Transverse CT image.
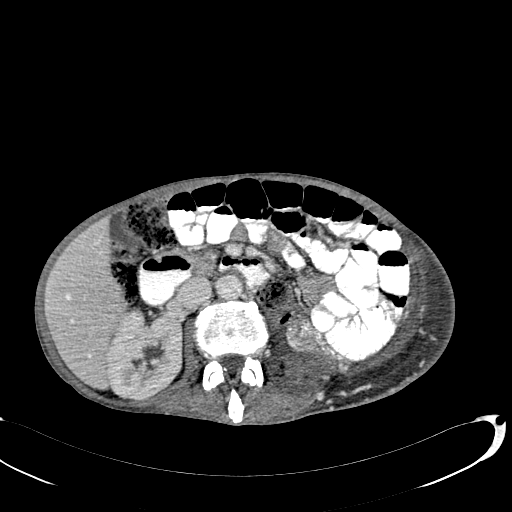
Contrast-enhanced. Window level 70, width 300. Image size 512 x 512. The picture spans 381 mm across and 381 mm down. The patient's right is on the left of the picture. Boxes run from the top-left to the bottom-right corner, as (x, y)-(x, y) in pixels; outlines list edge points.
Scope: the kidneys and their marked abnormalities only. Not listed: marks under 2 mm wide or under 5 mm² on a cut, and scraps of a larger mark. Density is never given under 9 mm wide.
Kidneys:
Right kidney (105, 309)-(184, 402). There is no left kidney.
No focal abnormality is marked in the right kidney on this image.